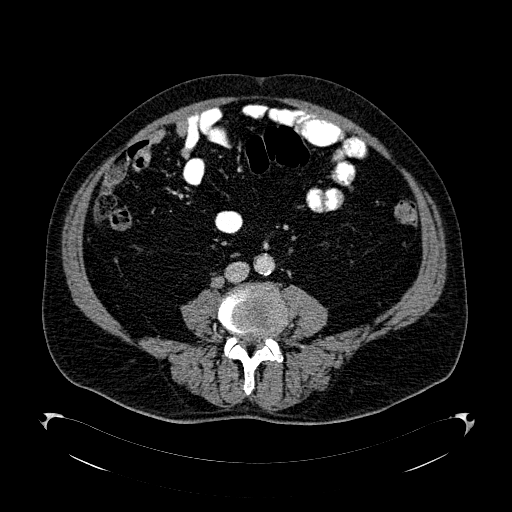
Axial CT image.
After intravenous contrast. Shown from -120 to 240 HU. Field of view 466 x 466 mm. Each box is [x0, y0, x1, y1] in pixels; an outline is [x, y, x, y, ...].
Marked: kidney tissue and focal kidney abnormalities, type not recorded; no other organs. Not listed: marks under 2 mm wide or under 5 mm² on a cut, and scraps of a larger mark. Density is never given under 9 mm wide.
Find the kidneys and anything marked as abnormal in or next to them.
This slice is about 3 cm below the level of the kidneys and shows no kidney.